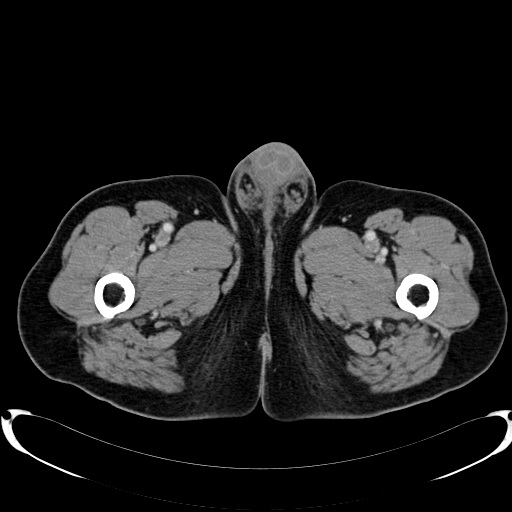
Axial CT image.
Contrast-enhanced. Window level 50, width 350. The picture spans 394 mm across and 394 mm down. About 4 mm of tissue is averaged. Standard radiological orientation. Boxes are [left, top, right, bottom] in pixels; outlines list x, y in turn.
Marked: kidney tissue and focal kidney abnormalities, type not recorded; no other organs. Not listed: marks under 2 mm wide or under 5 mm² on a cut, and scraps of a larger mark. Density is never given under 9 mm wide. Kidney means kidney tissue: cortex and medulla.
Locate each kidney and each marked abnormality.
No kidney is on this slice, which lies roughly 26 cm below the level of the kidneys.